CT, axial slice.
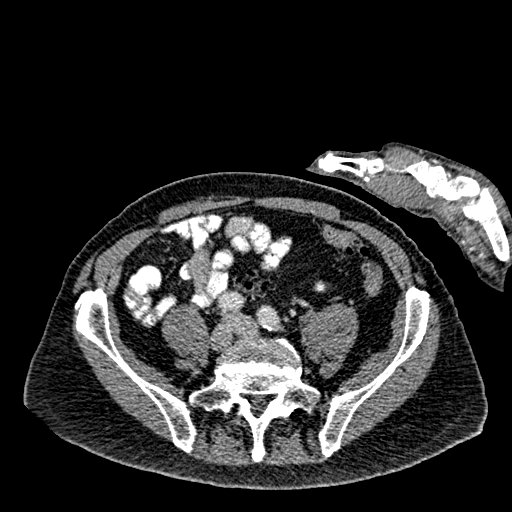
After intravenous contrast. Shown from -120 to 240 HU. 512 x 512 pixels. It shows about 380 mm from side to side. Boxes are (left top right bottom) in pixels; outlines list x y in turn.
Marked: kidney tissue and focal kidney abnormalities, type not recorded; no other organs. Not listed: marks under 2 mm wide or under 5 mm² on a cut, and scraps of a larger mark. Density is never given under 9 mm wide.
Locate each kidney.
No kidney is on this slice, which lies roughly 4 cm below the level of the kidney.
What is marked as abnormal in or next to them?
None.